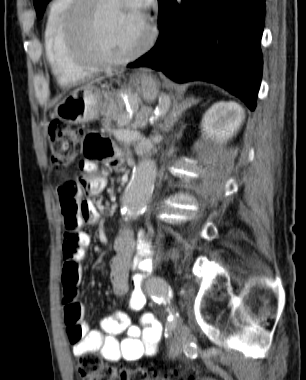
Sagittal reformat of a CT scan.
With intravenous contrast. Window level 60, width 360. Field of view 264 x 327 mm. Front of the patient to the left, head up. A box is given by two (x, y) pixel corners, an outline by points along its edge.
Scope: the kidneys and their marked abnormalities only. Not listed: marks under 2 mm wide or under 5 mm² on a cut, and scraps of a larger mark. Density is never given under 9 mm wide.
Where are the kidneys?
Left kidney tissue: (199, 98)-(247, 144).
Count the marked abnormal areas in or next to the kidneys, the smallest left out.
None.
The left kidney shows no marked focal lesion here.